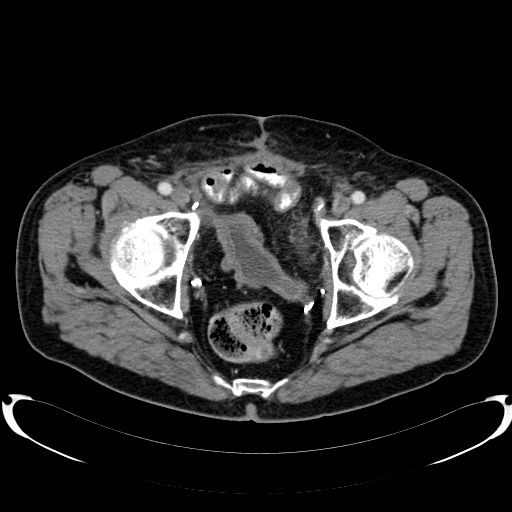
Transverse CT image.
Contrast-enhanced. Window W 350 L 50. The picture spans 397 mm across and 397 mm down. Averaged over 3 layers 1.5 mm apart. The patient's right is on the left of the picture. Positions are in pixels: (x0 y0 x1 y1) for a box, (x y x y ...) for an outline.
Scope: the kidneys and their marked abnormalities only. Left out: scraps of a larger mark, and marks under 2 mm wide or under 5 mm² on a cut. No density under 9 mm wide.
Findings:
No kidney is on this slice, which lies roughly 15 cm below the level of the kidneys.